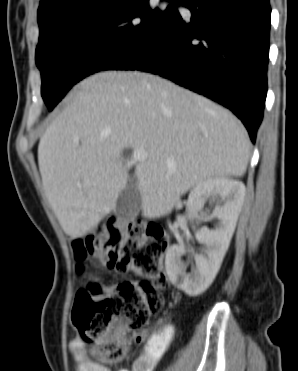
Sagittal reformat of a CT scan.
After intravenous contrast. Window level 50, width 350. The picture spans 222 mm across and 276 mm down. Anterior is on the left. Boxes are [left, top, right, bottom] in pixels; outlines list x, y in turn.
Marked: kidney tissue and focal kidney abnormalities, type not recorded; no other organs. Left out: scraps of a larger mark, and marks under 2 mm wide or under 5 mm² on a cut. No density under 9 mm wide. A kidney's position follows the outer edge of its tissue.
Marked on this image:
The right renal parenchyma is at [163, 175, 248, 298].
9 by 5 mm lesion of the right kidney, anterior lower third, at [174, 274, 184, 287].